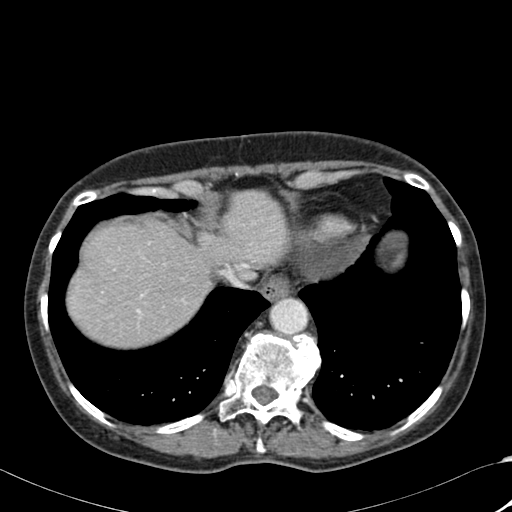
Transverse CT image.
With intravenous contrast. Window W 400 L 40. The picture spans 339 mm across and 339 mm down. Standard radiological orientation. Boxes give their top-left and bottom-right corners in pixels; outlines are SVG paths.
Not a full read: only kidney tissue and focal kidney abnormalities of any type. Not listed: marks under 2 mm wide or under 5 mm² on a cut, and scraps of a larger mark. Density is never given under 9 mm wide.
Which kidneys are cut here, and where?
The slice lies above the level of the kidney, by roughly 3 cm; no kidney tissue is cut.
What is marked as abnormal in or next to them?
None.